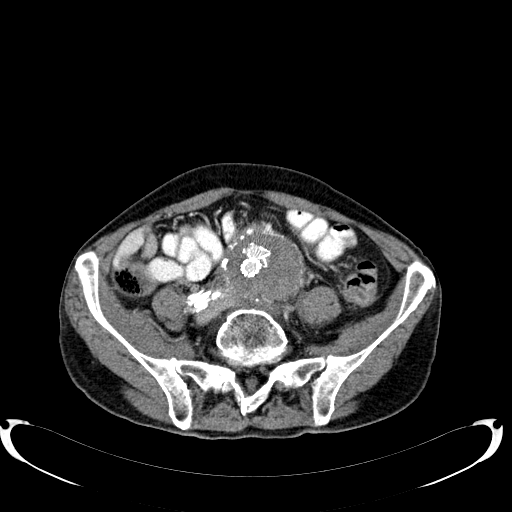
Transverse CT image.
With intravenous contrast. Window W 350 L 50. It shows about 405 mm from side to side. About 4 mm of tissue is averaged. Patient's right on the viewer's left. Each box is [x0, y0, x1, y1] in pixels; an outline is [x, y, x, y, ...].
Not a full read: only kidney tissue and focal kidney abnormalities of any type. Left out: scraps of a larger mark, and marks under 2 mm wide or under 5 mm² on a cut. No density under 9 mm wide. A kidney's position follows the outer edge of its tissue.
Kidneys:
This slice is roughly 4 cm below the level of the kidney and shows no kidney.